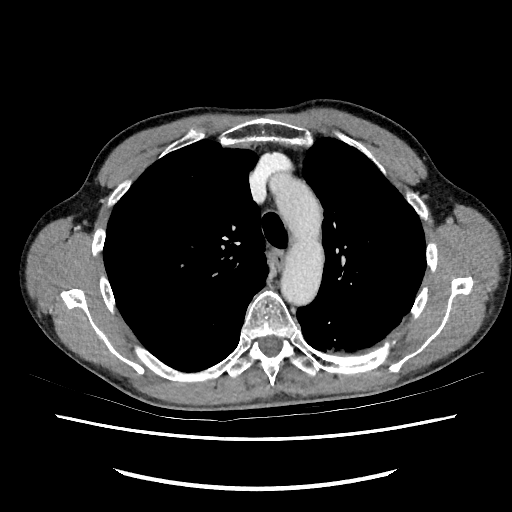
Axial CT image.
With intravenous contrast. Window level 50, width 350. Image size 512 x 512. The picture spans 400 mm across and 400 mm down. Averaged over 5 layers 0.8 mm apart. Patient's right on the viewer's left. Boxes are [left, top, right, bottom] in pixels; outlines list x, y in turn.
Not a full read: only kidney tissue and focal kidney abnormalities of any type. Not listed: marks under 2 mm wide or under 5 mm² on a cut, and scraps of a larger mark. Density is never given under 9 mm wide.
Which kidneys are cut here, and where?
This slice is about 19 cm above the level of the kidneys and shows no kidney.
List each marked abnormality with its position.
None.